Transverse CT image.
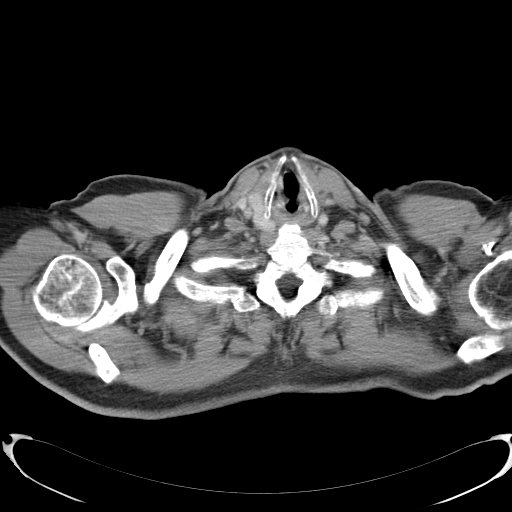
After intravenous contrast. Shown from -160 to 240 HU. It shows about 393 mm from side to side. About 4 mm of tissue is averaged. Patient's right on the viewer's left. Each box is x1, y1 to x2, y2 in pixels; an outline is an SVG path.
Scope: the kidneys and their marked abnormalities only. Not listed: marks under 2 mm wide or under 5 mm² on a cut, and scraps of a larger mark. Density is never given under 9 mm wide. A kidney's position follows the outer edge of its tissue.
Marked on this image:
No kidney is on this slice, which lies about 30 cm above the level of the kidneys.